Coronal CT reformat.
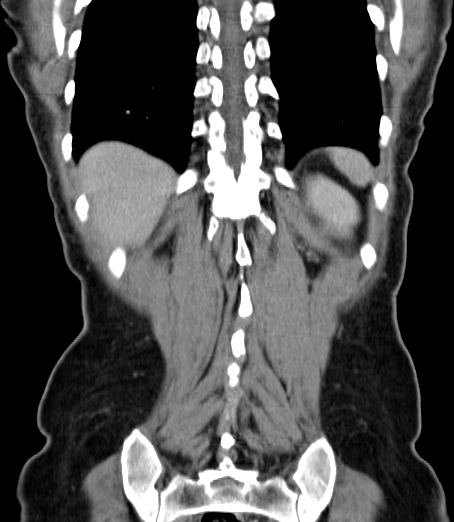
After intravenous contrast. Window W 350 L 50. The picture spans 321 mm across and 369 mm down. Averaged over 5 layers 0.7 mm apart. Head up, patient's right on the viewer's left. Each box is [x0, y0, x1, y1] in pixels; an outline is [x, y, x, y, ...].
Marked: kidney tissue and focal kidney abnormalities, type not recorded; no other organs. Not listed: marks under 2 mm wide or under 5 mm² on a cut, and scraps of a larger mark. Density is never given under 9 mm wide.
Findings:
The right kidney is not seen on this cut. Left kidney tissue: outline [318, 177, 325, 178, 339, 185, 354, 198, 358, 206, 359, 219, 347, 240, 340, 240, 337, 236, 326, 230, 323, 225, 318, 221, 317, 217, 314, 215, 308, 205, 306, 198, 307, 183, 309, 180].
The left kidney shows no marked focal abnormality here.